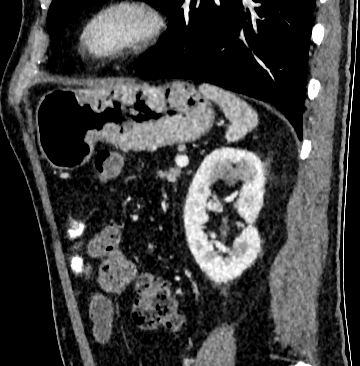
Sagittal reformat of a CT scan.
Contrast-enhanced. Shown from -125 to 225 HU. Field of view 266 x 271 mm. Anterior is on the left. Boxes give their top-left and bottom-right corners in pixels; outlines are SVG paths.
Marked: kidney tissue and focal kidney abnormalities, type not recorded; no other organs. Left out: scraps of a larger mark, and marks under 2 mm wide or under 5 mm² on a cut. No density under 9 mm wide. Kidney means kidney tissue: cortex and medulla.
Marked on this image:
Left kidney tissue: outline M223 147L245 149L258 156L259 159L262 161L265 169V192L264 204L254 224V227L258 231L259 238L261 241V249L257 257L251 266L247 268L237 279L228 283H215L212 282L201 271L199 265L197 264L189 250L187 236L185 234L184 228V204L192 180L204 159L210 153Z.
The left kidney shows no marked abnormality here.